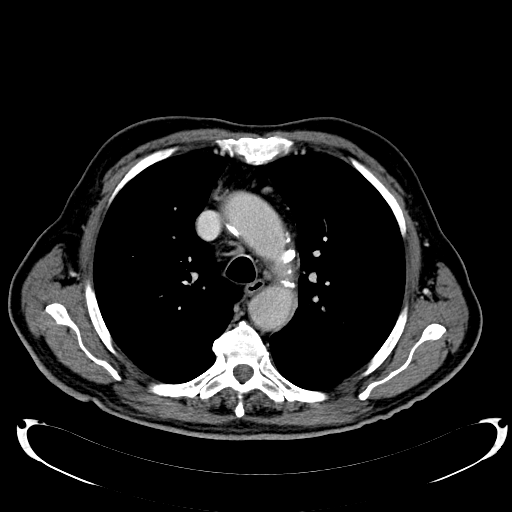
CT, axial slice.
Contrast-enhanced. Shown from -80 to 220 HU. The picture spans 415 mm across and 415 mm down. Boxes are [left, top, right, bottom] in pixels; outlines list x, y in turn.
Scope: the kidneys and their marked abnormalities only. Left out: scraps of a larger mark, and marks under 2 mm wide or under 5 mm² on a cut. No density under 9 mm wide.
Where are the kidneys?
This slice is roughly 22 cm above the level of the kidneys and shows no kidney.
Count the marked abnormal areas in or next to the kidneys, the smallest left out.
None.